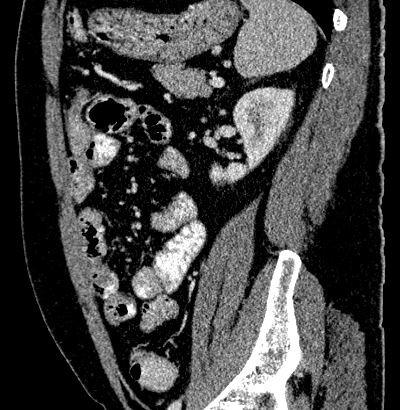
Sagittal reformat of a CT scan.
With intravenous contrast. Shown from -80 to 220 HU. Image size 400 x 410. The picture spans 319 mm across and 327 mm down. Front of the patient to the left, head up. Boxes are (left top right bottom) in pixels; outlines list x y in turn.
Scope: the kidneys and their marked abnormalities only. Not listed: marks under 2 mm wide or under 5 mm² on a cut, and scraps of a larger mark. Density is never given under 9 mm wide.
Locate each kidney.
Left kidney tissue: (208 85 296 186).
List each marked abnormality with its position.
No focal abnormality is marked in the left kidney on this image.